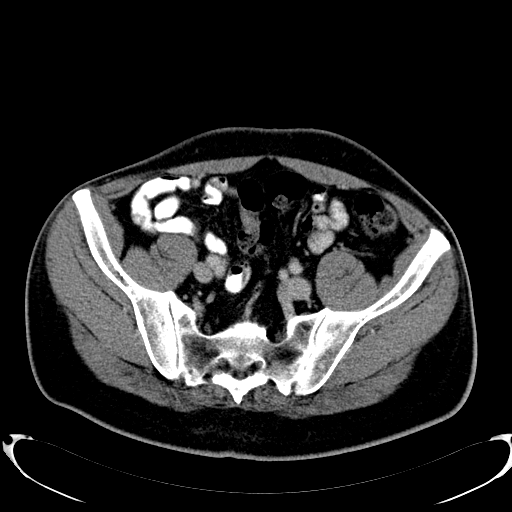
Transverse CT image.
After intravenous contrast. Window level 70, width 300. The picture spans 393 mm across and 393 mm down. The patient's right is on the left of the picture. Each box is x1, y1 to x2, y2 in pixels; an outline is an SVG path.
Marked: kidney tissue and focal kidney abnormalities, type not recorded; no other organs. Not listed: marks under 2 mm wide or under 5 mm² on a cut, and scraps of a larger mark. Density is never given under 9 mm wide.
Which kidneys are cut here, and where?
This slice is about 9 cm below the level of the kidneys and shows no kidney.
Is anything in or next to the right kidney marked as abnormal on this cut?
No.
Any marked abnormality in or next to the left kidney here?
No.